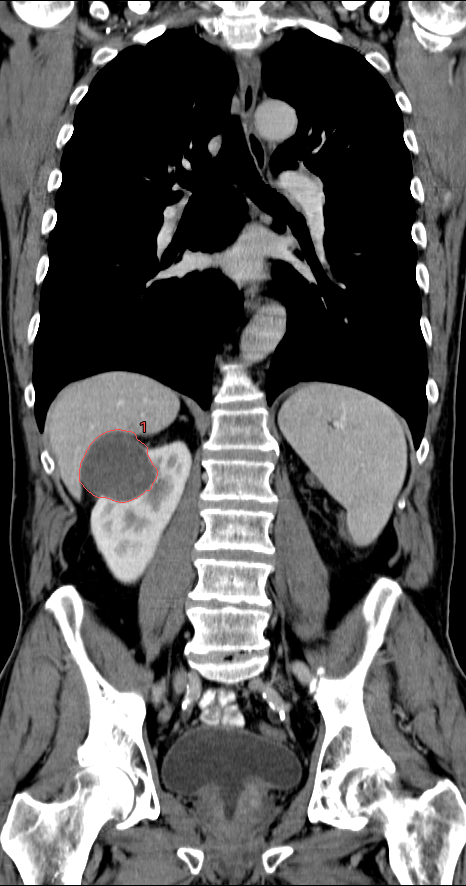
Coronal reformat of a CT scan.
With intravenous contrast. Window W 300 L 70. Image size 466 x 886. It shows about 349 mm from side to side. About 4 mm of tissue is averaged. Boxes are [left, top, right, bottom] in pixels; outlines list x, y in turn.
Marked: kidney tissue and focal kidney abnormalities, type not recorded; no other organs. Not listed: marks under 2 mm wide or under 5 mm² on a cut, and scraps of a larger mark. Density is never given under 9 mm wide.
Right kidney tissue: outline [174, 439, 181, 439, 186, 444, 191, 454, 191, 467, 181, 498, 178, 502, 173, 515, 163, 530, 158, 544, 155, 548, 154, 554, 143, 575, 135, 583, 122, 583, 111, 572, 106, 561, 98, 549, 91, 531, 90, 522, 92, 510, 99, 496, 101, 495, 117, 500, 127, 500, 136, 497, 140, 493, 148, 489, 156, 473, 155, 469, 150, 464, 146, 456, 146, 447, 157, 447, 164, 442, 170, 442]. The left kidney is not seen on this cut.
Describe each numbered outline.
1. Focal abnormality of the right kidney, lateral upper pole, 56 x 52 mm, about 35 HU inside, hypodense to the adjacent parenchyma (125 HU).